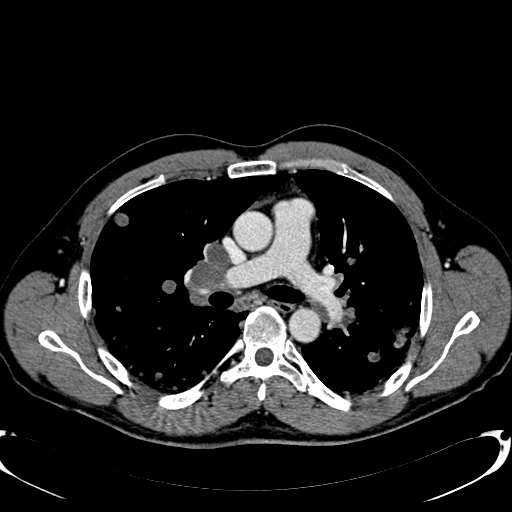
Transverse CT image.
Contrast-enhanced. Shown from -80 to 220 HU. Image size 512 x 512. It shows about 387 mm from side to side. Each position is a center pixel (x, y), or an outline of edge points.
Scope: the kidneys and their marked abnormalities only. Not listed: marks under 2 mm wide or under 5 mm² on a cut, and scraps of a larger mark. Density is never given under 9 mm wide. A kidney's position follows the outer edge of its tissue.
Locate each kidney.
No kidney is on this slice, which lies about 14 cm above the level of the kidney.
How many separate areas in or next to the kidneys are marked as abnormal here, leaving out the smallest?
None.